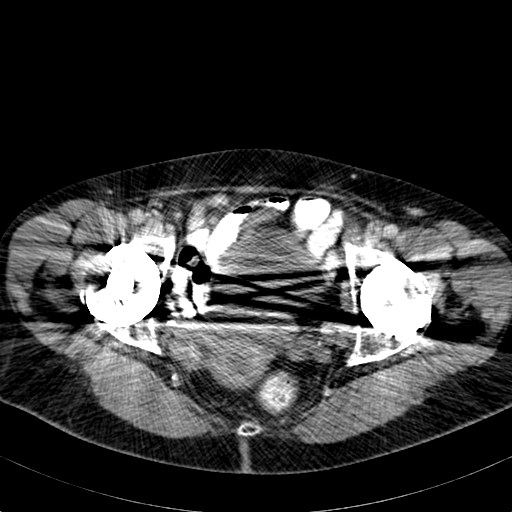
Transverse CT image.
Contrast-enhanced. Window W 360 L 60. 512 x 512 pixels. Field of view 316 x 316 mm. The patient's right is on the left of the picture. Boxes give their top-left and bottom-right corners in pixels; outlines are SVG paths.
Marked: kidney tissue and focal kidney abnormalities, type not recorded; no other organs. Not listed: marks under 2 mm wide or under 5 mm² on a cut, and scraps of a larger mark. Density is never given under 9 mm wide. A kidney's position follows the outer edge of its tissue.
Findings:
The slice lies below the level of the kidneys, by about 16 cm; no kidney tissue is cut.